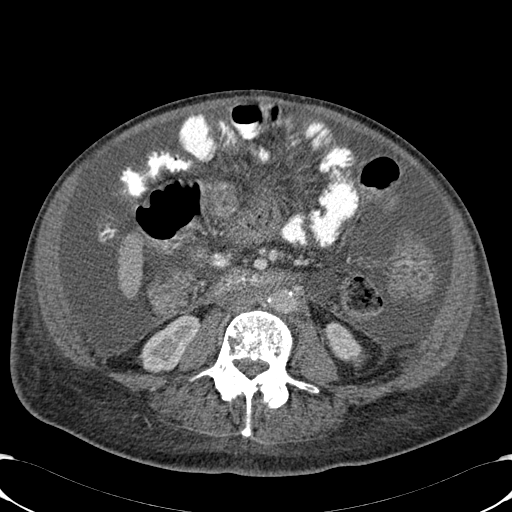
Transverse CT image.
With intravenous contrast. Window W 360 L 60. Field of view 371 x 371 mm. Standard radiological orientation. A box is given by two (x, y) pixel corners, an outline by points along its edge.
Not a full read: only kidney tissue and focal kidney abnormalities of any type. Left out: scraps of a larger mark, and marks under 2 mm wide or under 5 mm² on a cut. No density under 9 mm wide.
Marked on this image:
Right kidney tissue: outline (184, 316) (197, 317) (199, 319) (200, 328) (199, 333) (196, 335) (195, 339) (190, 343) (188, 348) (185, 350) (184, 356) (179, 361) (177, 366) (173, 370) (161, 371) (160, 373) (153, 373) (152, 371) (145, 370) (144, 364) (139, 359) (139, 356) (141, 355) (142, 349) (144, 348) (146, 342) (153, 335) (163, 330) (168, 324) (174, 322) (179, 317), cut through its lower third. Left kidney tissue: outline (333, 323) (338, 324) (350, 333) (359, 343) (362, 351) (362, 358) (360, 360) (355, 360) (348, 362) (341, 359) (336, 354) (327, 335) (328, 326); the slice crosses its lower third.
No focal abnormality is marked in either kidney on this image.